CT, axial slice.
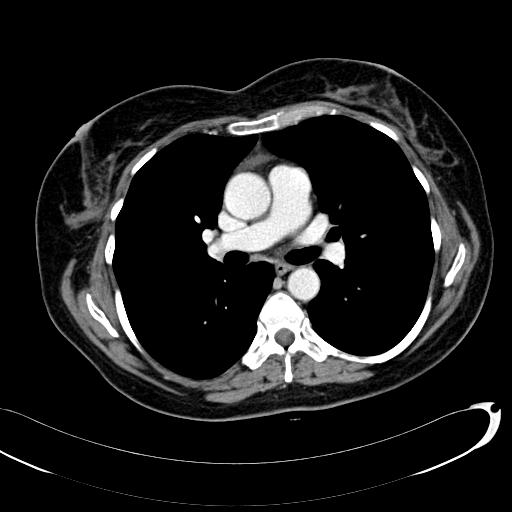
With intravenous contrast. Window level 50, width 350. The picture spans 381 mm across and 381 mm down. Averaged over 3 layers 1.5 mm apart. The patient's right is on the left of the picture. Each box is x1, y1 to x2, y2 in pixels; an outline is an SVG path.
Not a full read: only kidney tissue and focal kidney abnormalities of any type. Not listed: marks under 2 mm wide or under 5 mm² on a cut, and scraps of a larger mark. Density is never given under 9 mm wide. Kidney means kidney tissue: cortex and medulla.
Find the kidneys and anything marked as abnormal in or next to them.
No kidney is on this slice, which lies roughly 16 cm above the level of the kidneys.